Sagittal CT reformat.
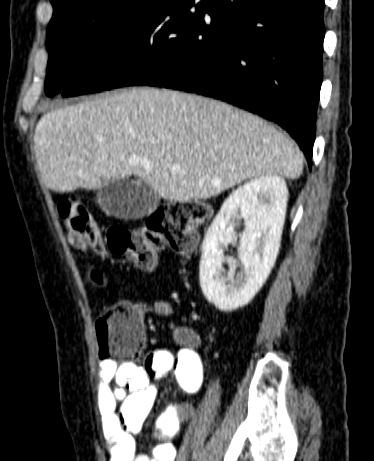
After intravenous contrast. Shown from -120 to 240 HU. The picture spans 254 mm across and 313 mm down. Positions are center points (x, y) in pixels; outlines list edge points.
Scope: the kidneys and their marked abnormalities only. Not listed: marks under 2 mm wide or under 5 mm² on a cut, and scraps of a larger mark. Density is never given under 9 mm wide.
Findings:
Right kidney tissue: outline (268, 174) (277, 174) (282, 177) (288, 190) (288, 201) (285, 213) (284, 227) (281, 237) (281, 247) (278, 251) (273, 269) (266, 282) (251, 300) (244, 307) (240, 307) (235, 311) (220, 311) (205, 296) (200, 282) (199, 263) (201, 261) (202, 247) (204, 244) (206, 230) (212, 224) (215, 219) (215, 216) (230, 195) (232, 190) (244, 183) (247, 183) (254, 179) (259, 179).
No lesion is recorded in the right kidney on this cut.